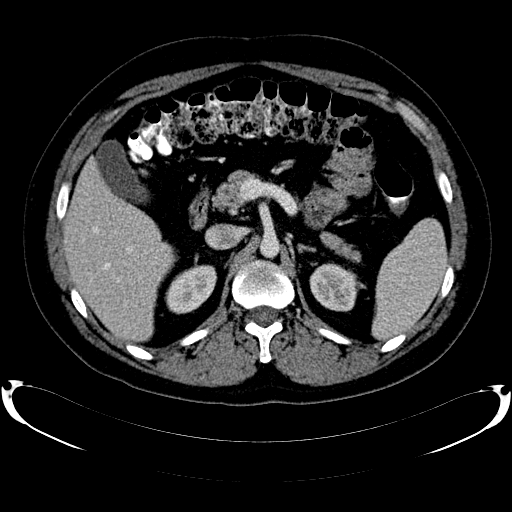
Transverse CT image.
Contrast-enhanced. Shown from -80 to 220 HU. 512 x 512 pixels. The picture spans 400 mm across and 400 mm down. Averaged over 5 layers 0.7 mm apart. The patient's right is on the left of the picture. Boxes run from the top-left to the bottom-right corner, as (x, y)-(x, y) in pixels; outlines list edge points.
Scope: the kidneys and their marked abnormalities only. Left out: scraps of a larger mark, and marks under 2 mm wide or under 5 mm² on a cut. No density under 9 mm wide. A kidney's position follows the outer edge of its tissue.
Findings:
Right kidney tissue: outline (207, 265) (212, 266) (216, 273) (215, 287) (212, 290) (210, 296) (195, 310) (181, 312) (180, 314) (177, 312) (170, 310) (168, 303) (166, 302) (166, 293) (168, 292) (173, 280) (186, 270) (196, 268) (197, 266), at the level of its upper third. Left kidney tissue: outline (326, 264) (340, 266) (341, 268) (355, 275) (357, 283) (357, 294) (355, 305) (351, 310) (330, 310) (329, 308) (321, 305) (312, 294) (310, 285) (311, 276) (319, 266), at the level of its upper third.
No abnormality is recorded in either kidney on this cut.